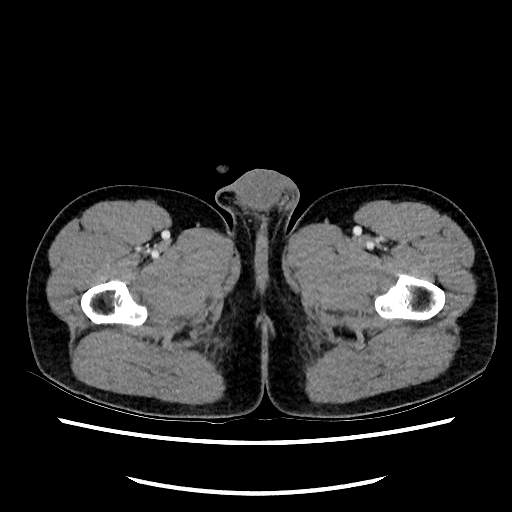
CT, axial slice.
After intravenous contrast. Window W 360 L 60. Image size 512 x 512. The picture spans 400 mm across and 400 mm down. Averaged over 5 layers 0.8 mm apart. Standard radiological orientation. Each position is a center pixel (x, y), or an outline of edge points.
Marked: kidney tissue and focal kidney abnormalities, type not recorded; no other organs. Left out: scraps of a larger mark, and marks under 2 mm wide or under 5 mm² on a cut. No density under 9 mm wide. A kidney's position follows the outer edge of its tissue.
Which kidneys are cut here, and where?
No kidney is on this slice, which lies about 26 cm below the level of the kidneys.
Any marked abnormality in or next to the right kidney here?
No.
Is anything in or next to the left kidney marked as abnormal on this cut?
No.